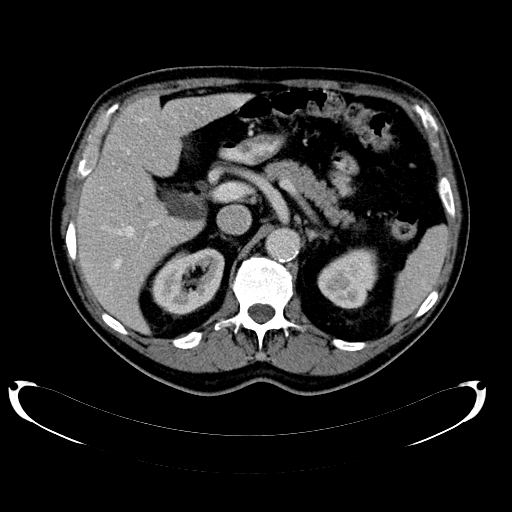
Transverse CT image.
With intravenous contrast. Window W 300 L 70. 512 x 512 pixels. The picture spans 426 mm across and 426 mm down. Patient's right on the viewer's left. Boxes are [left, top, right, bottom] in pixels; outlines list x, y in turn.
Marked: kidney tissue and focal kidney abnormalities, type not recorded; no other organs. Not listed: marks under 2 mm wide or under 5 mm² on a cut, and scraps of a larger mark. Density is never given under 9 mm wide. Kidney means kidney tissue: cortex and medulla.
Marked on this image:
Right kidney tissue: outline [204, 249, 214, 249, 220, 253, 224, 258, 224, 270, 221, 279, 221, 284, 214, 298, 206, 305, 186, 315, 174, 314, 167, 310, 163, 310, 153, 299, 152, 296, 153, 284, 160, 269, 165, 263, 181, 252, 186, 252, 189, 254, 201, 251]. Left kidney tissue: outline [359, 248, 365, 248, 374, 254, 376, 262, 374, 286, 367, 292, 366, 301, 361, 307, 355, 309, 341, 308, 336, 306, 321, 292, 319, 287, 319, 275, 327, 265, 338, 257].
No focal abnormality is recorded in either kidney on this cut.